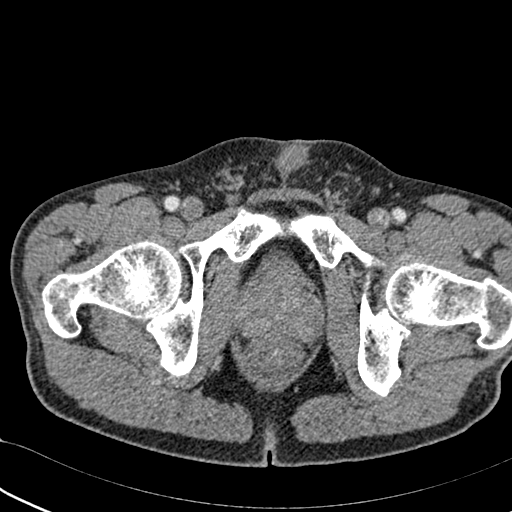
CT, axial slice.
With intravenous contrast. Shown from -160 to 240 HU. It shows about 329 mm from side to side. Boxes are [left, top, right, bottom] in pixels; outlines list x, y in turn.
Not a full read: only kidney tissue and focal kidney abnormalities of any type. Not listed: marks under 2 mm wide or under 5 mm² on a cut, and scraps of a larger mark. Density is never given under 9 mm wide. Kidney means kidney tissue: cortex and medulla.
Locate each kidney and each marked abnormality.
This slice is roughly 20 cm below the level of the kidney and shows no kidney.